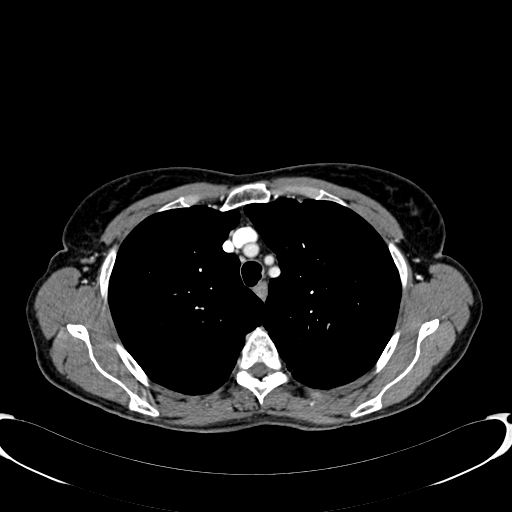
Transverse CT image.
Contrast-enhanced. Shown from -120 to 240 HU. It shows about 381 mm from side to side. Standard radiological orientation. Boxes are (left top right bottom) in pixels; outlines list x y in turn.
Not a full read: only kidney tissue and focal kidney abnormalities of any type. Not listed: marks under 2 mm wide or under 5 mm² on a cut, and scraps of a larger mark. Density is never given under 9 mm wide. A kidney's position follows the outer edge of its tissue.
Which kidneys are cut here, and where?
No kidney is on this slice, which lies roughly 21 cm above the level of the kidneys.
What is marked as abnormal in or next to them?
None.